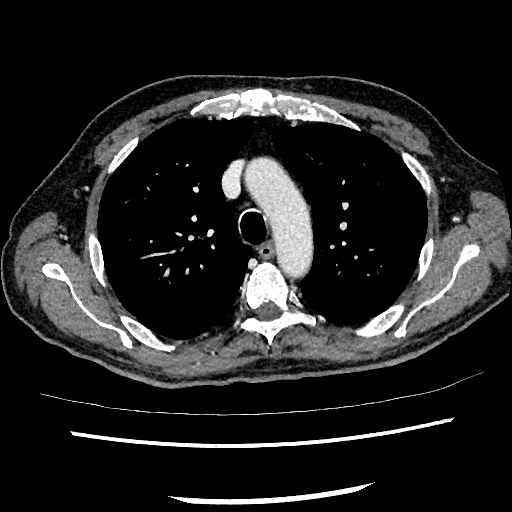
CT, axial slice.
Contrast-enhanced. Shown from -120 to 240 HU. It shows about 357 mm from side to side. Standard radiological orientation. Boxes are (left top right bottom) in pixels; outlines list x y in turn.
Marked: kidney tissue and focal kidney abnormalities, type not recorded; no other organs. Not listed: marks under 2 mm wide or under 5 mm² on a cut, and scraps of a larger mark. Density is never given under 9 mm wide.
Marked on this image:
This slice is roughly 18 cm above the level of the kidneys and shows no kidney.